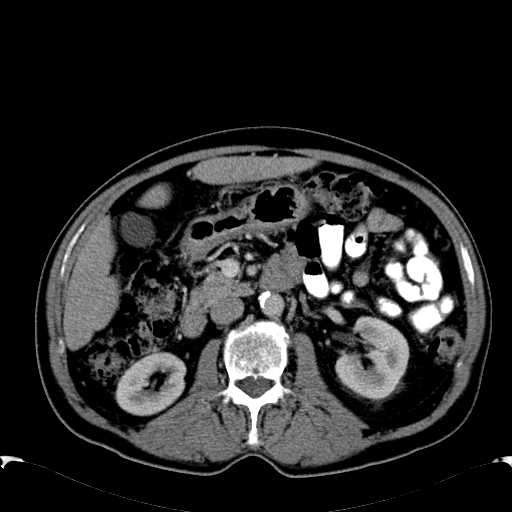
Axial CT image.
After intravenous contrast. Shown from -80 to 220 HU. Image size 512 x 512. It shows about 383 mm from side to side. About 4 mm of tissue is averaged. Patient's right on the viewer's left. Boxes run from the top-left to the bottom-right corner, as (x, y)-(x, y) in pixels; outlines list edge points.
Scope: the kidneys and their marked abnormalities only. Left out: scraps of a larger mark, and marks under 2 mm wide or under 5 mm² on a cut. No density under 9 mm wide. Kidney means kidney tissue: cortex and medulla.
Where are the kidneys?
Right kidney (114, 351)-(188, 418). Left kidney (333, 315)-(411, 400), cut through its mid portion.
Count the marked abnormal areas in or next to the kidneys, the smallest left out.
None.
No lesion is recorded in either kidney on this cut.